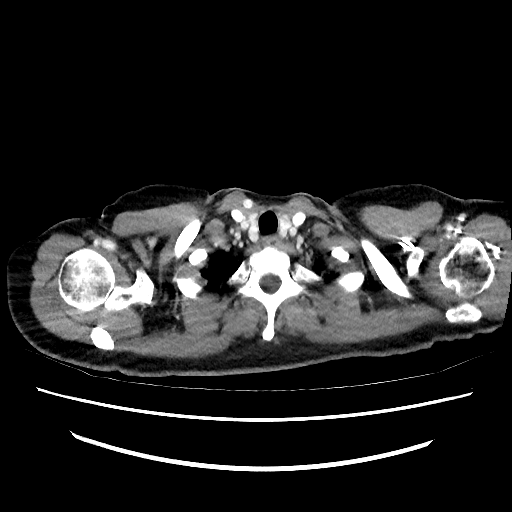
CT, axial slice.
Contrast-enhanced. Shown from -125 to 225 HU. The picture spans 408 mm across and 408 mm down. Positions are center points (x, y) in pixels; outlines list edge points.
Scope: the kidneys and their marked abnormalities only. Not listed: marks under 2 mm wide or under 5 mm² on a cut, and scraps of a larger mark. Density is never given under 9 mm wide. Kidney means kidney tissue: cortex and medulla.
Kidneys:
This slice is roughly 26 cm above the level of the kidneys and shows no kidney.